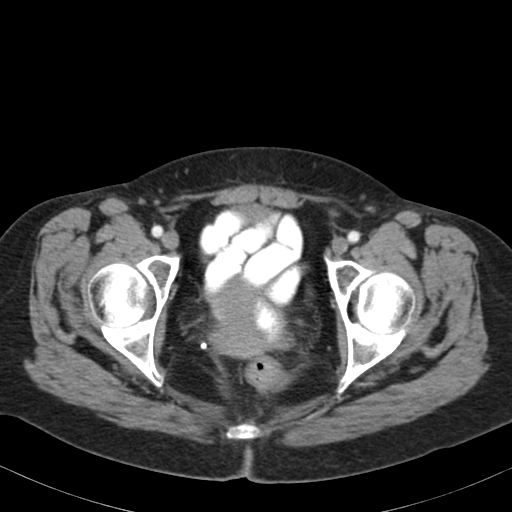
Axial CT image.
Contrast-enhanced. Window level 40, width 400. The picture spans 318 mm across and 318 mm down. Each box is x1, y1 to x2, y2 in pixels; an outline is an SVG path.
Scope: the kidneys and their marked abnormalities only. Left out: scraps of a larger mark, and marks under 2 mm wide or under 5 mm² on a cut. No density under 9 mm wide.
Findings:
No kidney is on this slice, which lies roughly 18 cm below the level of the kidneys.